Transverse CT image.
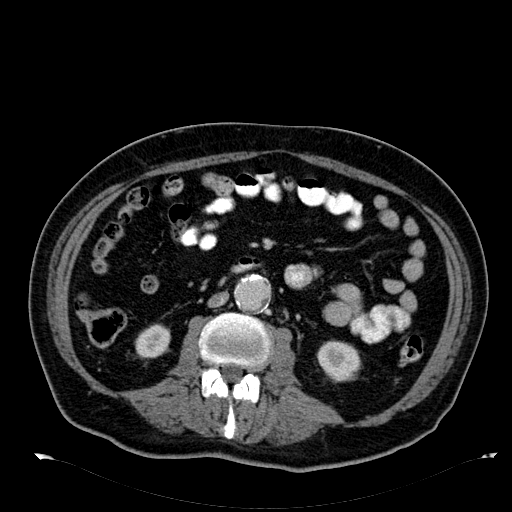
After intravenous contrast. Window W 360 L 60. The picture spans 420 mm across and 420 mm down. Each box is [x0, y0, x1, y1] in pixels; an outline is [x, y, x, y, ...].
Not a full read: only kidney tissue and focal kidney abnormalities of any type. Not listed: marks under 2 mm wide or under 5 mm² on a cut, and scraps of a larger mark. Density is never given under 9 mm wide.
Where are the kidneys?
The right renal parenchyma is at [135, 322, 173, 360], at the level of its lower third. Left kidney tissue: [315, 338, 363, 384], cut through its lower third.
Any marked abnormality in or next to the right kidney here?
No. No lesion is recorded in the right kidney on this cut.
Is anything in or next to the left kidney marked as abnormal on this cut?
None to list on this cut.